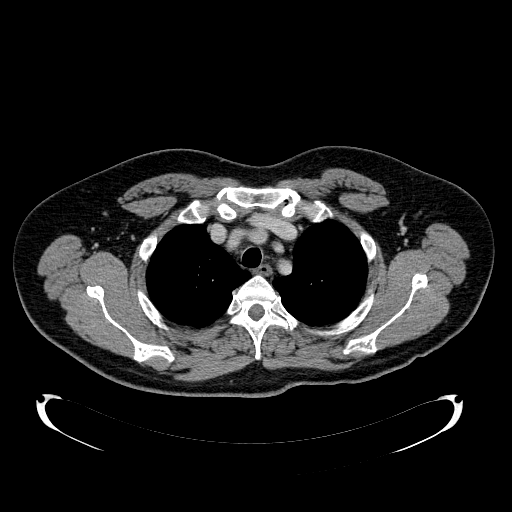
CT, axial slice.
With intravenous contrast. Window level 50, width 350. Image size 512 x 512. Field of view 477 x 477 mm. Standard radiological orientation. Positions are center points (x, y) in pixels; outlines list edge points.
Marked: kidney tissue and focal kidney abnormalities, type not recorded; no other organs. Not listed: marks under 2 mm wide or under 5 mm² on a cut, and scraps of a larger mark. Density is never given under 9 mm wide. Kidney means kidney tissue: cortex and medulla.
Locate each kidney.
No kidney is on this slice, which lies about 22 cm above the level of the kidneys.
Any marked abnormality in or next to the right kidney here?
No.
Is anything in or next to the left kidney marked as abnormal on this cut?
No.